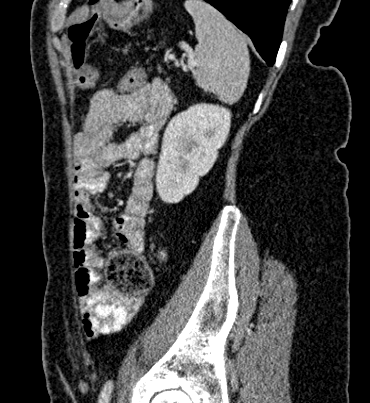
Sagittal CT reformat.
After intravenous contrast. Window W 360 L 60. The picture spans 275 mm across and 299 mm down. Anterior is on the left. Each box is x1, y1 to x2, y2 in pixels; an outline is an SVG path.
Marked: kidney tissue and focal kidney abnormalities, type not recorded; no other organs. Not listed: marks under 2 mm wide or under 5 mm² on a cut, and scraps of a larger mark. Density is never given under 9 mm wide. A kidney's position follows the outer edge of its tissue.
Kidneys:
Left kidney tissue: outline M197 105L217 106L226 109L229 112L231 124L229 126L228 137L224 145L220 148L212 168L198 180V183L193 191L177 203H167L159 196L157 190L158 164L161 158L163 137L165 135L166 128L174 117L187 109Z.
No lesion is recorded in the left kidney on this cut.